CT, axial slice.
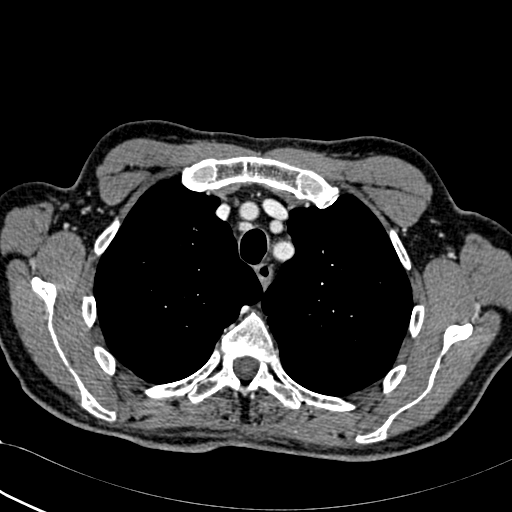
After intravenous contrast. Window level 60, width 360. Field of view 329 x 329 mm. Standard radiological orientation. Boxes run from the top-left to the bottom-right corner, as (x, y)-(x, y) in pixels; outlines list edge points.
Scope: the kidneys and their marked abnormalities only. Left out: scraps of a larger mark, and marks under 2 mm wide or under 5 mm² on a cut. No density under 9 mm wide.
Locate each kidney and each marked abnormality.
The slice lies above the level of the kidney, by about 22 cm; no kidney tissue is cut.